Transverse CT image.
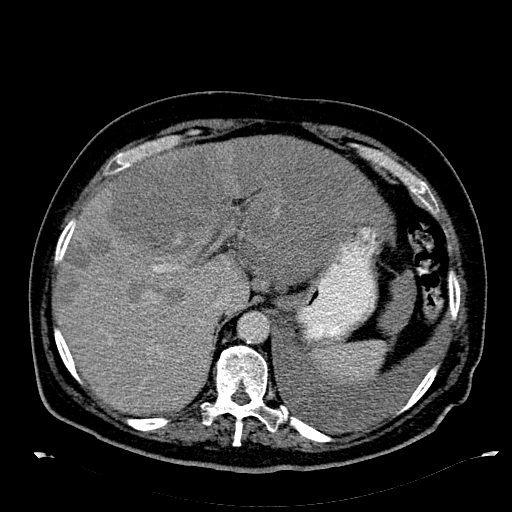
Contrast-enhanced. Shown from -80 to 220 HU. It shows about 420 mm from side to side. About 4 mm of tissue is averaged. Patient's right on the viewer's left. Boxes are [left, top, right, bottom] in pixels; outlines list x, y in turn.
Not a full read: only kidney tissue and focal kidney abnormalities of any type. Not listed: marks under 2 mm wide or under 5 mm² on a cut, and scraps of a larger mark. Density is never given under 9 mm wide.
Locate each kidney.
This slice is roughly 4 cm above the level of the kidneys and shows no kidney.
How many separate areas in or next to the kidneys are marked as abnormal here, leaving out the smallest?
None.